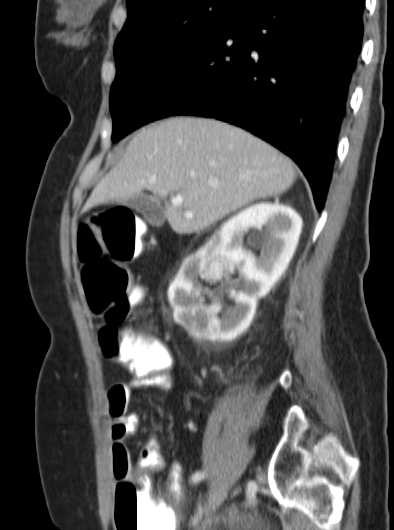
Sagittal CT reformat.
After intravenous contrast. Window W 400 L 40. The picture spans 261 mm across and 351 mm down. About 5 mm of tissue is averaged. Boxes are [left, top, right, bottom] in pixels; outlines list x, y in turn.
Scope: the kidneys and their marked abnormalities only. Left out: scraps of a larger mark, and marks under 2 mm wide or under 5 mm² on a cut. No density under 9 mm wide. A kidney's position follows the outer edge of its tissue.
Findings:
Right kidney [165, 201, 304, 346].